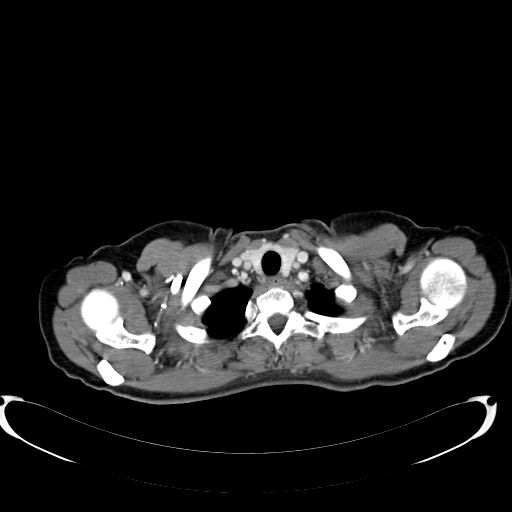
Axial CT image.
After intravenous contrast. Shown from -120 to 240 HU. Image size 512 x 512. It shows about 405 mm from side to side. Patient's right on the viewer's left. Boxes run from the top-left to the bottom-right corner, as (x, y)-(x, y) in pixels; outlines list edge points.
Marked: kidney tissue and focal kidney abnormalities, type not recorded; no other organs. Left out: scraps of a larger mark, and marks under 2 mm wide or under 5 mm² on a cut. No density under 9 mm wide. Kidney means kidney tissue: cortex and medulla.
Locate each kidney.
No kidney is on this slice, which lies roughly 26 cm above the level of the kidney.
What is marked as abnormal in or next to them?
None.